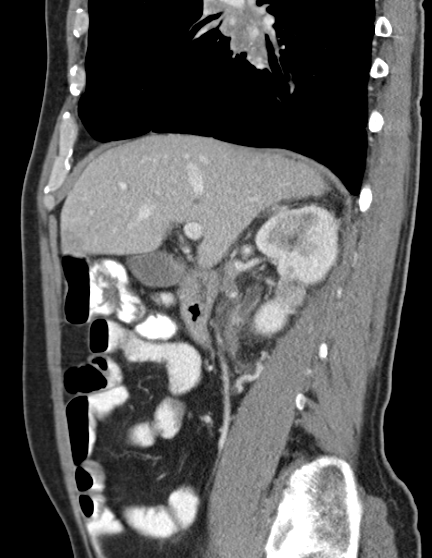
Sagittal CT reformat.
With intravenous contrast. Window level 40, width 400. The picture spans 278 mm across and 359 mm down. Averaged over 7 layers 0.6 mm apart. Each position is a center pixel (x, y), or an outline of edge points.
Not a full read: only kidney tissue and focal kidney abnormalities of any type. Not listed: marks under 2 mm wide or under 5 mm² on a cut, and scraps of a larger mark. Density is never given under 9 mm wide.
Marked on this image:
Right kidney tissue: in two parts, outline (306, 206) (317, 206) (330, 211) (338, 223) (338, 238) (335, 256) (328, 265) (322, 278) (308, 287) (298, 284) (290, 275) (287, 275) (280, 281) (280, 275) (277, 266) (279, 263) (260, 250) (257, 247) (256, 243) (258, 231) (262, 226) (267, 223) (271, 211) (278, 207) (290, 207) (299, 209) and outline (278, 298) (282, 298) (284, 303) (290, 305) (292, 307) (287, 315) (282, 328) (274, 333) (265, 334) (258, 331) (256, 329) (256, 317) (260, 308) (266, 302).
| Finding | Site and notes | Size | Density | Location |
|---|---|---|---|---|
| abnormality, right kidney | interpolar region | 2.2 x 1.9 cm | average density 90 HU, hypodense to the adjacent parenchyma (145 HU) | center (291, 291) |